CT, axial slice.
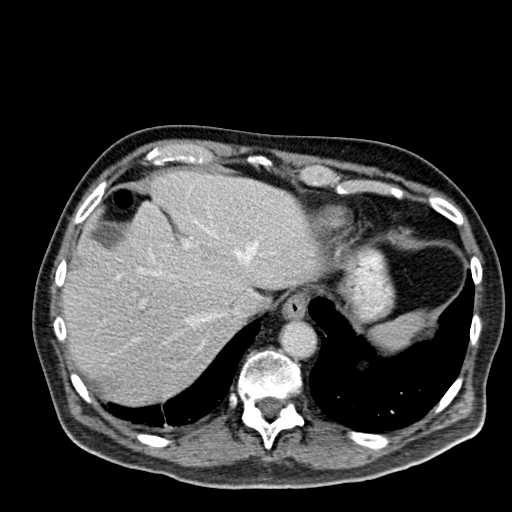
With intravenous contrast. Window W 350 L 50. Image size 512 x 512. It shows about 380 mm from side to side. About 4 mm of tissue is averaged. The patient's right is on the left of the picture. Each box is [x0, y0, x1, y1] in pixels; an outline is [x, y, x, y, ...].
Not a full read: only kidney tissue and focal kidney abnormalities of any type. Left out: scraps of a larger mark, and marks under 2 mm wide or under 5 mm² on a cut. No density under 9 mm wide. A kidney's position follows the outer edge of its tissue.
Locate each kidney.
This slice is about 5 cm above the level of the kidney and shows no kidney.
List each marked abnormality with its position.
None.